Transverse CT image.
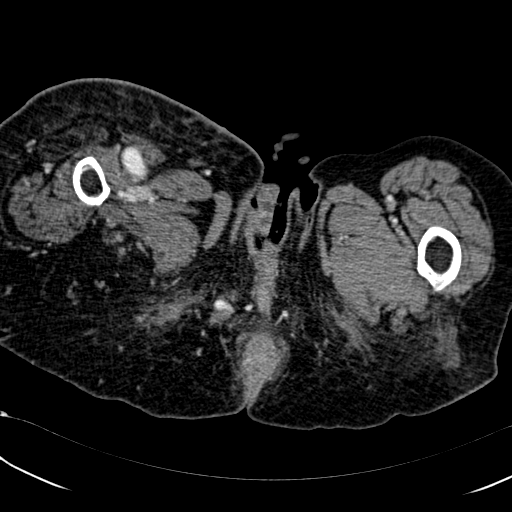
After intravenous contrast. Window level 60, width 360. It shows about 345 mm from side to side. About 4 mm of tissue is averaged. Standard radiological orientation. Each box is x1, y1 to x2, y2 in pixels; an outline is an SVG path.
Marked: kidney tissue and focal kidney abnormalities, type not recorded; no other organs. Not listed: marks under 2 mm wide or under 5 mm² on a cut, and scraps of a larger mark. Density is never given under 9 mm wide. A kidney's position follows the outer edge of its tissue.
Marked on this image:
The slice lies below the level of the kidney, by about 26 cm; no kidney tissue is cut.